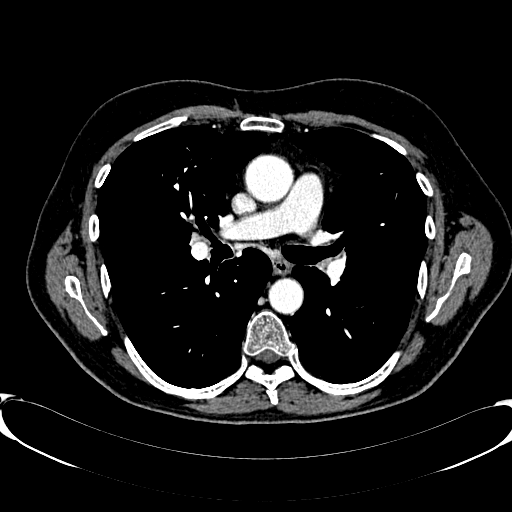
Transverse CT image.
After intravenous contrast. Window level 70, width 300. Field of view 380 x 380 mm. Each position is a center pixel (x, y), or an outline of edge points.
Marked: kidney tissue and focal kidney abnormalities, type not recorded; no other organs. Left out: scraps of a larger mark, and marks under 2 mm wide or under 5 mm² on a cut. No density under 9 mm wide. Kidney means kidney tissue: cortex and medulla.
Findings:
This slice is roughly 18 cm above the level of the kidneys and shows no kidney.